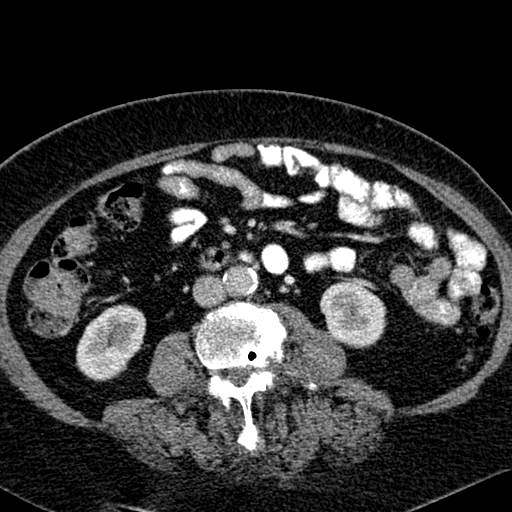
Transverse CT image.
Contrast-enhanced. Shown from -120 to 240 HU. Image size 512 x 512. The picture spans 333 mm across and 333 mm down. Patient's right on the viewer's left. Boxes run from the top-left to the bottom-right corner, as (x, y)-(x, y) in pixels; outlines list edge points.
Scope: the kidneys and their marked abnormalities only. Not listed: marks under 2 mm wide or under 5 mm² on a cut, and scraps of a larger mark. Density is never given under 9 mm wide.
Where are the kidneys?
Right kidney (75, 303)-(148, 382), cut through its lower pole. Left kidney tissue: (319, 281)-(388, 349), cut through its lower pole.
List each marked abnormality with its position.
No abnormality is recorded in either kidney on this cut.